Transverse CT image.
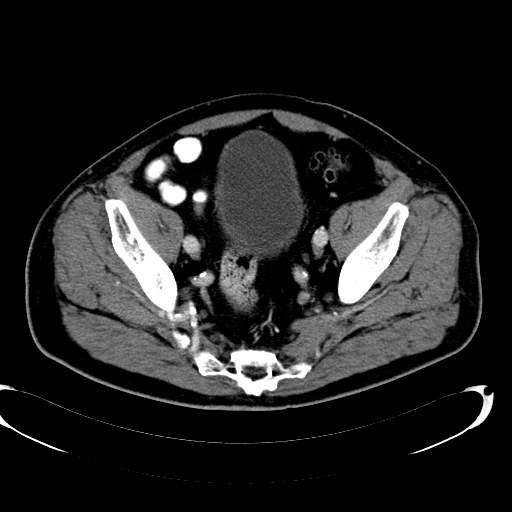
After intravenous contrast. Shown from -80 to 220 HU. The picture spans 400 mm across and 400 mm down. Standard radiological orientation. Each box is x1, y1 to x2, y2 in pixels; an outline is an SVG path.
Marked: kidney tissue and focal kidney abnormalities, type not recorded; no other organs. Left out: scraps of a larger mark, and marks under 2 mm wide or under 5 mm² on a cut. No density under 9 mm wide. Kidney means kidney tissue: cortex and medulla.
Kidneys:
No kidney is on this slice, which lies about 11 cm below the level of the kidney.